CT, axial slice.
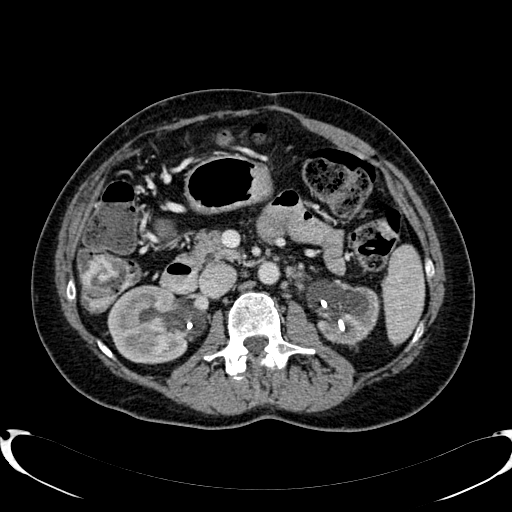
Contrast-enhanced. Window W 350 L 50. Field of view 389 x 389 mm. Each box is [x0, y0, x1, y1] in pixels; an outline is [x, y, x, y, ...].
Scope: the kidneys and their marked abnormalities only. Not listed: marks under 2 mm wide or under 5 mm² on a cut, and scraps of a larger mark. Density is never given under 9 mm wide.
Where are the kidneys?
Right kidney tissue: [106, 284, 189, 367]; the slice crosses its middle third. The left renal parenchyma is at [317, 285, 381, 346], cut through its middle third.
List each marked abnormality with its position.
No focal abnormality is marked in either kidney on this image.